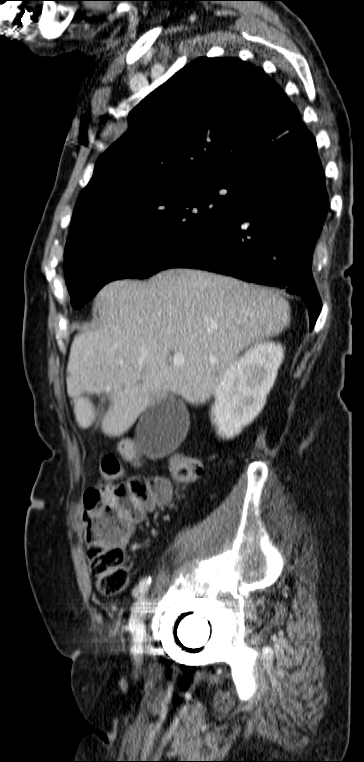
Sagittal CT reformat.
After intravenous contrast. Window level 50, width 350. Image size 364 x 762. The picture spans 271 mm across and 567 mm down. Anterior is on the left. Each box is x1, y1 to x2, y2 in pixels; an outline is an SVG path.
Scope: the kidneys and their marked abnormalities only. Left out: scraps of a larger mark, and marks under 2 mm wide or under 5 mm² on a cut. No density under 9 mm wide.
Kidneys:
Right kidney tissue: outline M264 341H274L280 344L284 349V360L281 367L277 370L275 383L266 399V403L262 411L255 418L254 421L233 438H223L215 429V425L213 423L215 417L211 416V411L215 402L214 391L227 369L248 349L258 344H261Z.